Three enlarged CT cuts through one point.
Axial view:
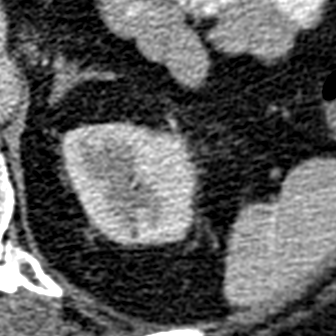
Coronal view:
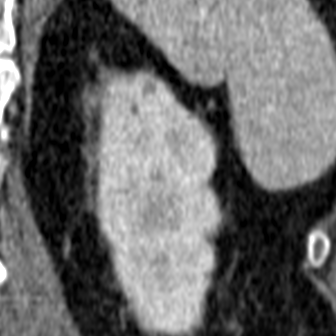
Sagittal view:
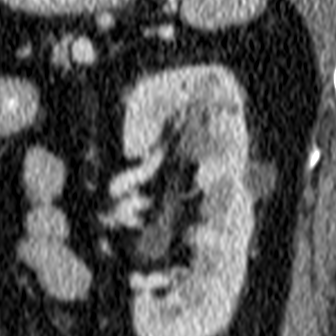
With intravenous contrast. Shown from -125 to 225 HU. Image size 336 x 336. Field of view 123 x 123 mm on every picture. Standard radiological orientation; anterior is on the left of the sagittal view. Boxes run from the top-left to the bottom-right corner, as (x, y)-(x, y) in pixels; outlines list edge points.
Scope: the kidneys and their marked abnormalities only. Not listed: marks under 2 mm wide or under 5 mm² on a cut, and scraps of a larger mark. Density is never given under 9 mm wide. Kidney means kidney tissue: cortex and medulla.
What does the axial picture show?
Left kidney (59, 121)-(198, 248); the slice crosses its upper third.
- Left renal focal lesion, at (127, 226)-(140, 242); under 5 mm on this cut.
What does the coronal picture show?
Left kidney tissue: (93, 70)-(225, 335).
Left renal focal lesion, at (128, 105)-(140, 117); smaller than 5 mm in this plane.
The left kidney has a focal lesion of 5 by 3 mm, upper third, at (141, 77)-(154, 96).
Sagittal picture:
Left kidney tissue: outline (210, 63) (216, 63) (224, 69) (231, 71) (236, 79) (239, 89) (243, 92) (245, 100) (245, 125) (248, 136) (248, 152) (253, 159) (246, 164) (240, 178) (240, 181) (248, 193) (260, 199) (254, 209) (254, 231) (250, 239) (248, 249) (244, 285) (237, 299) (237, 304) (231, 321) (217, 335) (137, 335) (134, 327) (134, 300) (136, 295) (140, 292) (148, 292) (158, 297) (165, 296) (173, 286) (173, 278) (184, 271) (193, 261) (194, 232) (201, 218) (200, 207) (203, 200) (203, 196) (198, 192) (196, 187) (196, 177) (198, 173) (198, 160) (205, 146) (205, 129) (201, 124) (197, 127) (191, 127) (183, 118) (174, 120) (164, 130) (160, 142) (154, 152) (150, 153) (143, 160) (127, 160) (124, 154) (125, 106) (135, 88) (145, 79) (153, 77) (164, 71) (178, 69) (184, 66) (206, 65).
- Focal lesion of the left kidney, at (226, 103)-(241, 118); under 5 mm on this cut.
- 16 by 14 mm focal lesion of the left kidney, posterior part, at (238, 159)-(281, 203).
The focal lesion at (127, 226)-(140, 242) (axial), (128, 105)-(140, 117) (coronal) and (226, 103)-(241, 118) (sagittal) is one and the same: left kidney, posterior upper third, under 5 mm on the axial cut.